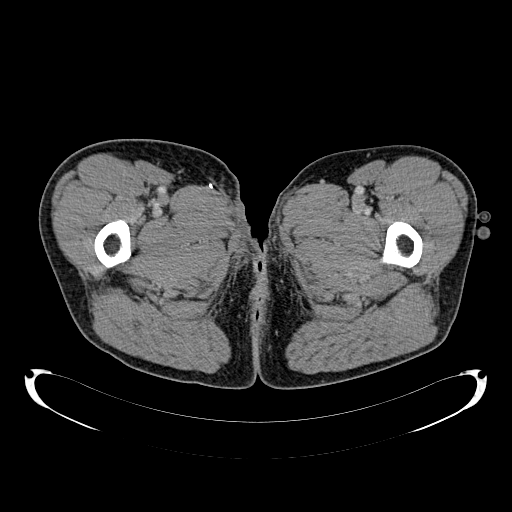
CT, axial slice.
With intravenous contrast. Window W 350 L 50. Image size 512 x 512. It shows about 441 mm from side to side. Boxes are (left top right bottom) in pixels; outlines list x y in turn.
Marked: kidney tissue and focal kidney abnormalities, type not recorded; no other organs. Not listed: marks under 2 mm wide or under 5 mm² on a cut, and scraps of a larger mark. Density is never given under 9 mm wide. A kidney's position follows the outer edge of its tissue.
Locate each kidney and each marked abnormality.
This slice is about 23 cm below the level of the kidneys and shows no kidney.